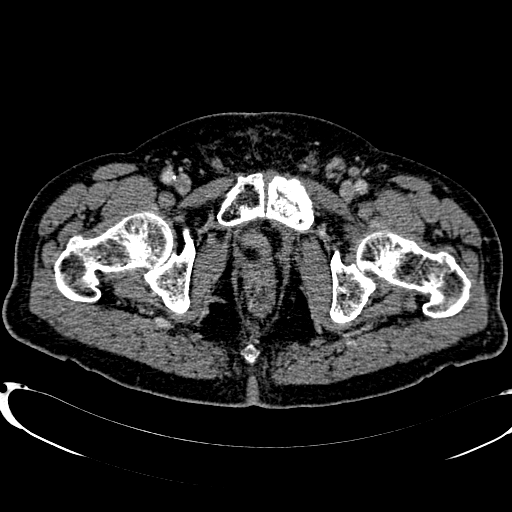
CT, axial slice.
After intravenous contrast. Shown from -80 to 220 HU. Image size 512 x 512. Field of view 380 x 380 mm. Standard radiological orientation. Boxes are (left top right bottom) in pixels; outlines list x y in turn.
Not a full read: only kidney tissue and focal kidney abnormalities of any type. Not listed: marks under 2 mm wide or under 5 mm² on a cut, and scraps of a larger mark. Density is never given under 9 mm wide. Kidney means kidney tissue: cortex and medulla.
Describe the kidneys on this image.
The slice lies below the level of the kidney, by about 16 cm; no kidney tissue is cut.